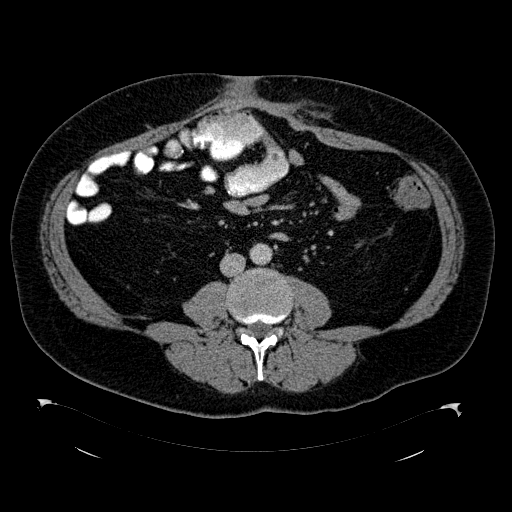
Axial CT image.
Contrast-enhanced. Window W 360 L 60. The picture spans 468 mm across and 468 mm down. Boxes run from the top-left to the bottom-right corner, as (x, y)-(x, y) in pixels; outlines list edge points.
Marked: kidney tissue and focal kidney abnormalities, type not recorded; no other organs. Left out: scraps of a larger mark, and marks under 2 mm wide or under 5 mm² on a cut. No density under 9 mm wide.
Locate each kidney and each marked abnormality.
No kidney is on this slice, which lies less than 3 cm below the level of the kidneys.